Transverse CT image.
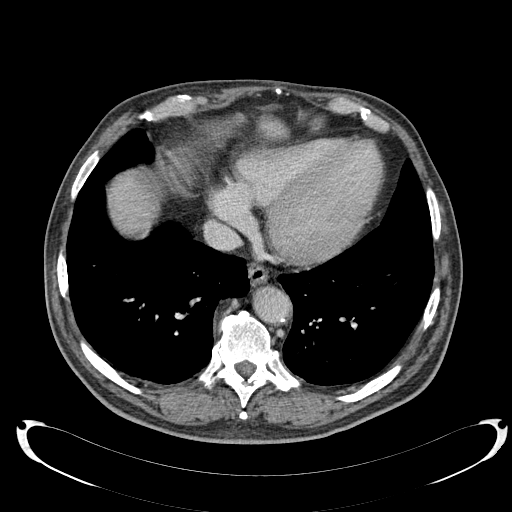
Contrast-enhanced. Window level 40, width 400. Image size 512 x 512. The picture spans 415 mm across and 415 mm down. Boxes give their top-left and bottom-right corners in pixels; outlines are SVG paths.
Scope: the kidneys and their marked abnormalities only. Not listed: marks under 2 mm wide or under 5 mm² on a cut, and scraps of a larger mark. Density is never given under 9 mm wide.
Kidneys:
This slice is roughly 9 cm above the level of the kidneys and shows no kidney.